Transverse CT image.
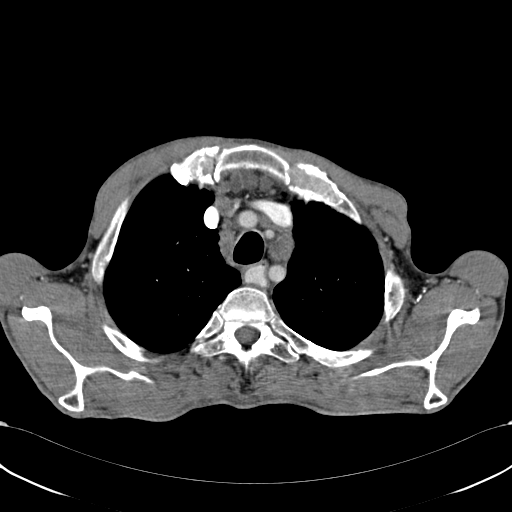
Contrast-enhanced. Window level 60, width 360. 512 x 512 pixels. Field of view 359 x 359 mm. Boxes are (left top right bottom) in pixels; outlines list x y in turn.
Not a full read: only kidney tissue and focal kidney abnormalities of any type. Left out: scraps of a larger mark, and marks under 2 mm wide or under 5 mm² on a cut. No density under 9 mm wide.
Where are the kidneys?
No kidney is on this slice, which lies about 27 cm above the level of the kidney.
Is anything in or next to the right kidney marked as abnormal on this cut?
No.
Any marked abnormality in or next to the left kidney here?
No.